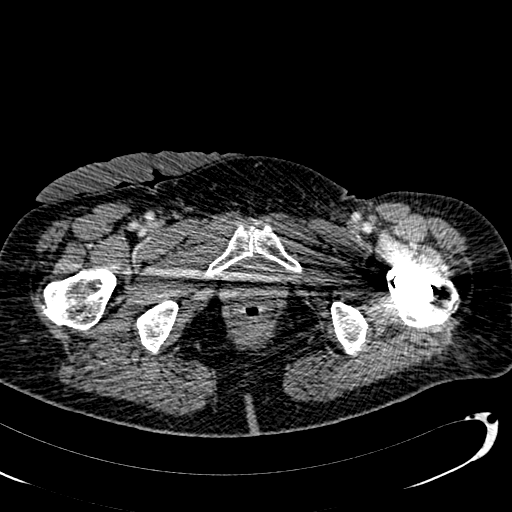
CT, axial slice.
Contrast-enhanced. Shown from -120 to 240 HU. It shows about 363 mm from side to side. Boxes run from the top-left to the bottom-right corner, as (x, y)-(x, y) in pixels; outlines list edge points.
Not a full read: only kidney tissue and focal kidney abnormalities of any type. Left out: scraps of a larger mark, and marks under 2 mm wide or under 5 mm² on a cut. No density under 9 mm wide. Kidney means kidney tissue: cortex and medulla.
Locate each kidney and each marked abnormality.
This slice is roughly 17 cm below the level of the kidneys and shows no kidney.